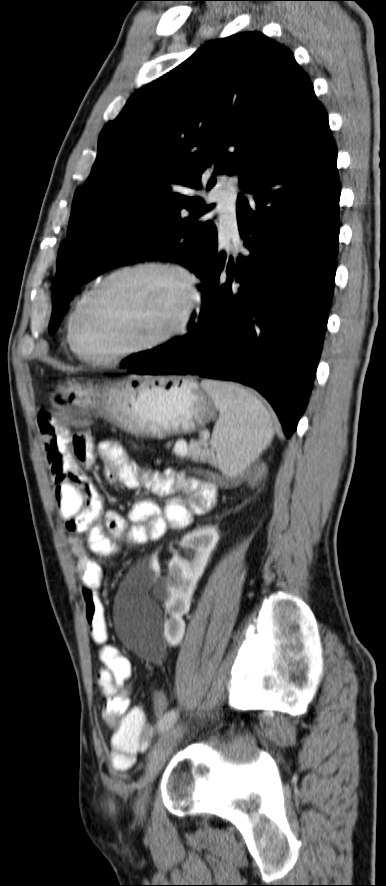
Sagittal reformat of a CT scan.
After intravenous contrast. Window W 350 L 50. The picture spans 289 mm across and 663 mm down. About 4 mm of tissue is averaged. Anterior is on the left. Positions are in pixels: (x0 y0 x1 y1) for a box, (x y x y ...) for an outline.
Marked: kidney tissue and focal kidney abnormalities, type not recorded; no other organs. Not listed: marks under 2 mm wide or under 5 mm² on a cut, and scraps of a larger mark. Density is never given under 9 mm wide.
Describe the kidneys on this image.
The left renal parenchyma is at (162 523 221 649).